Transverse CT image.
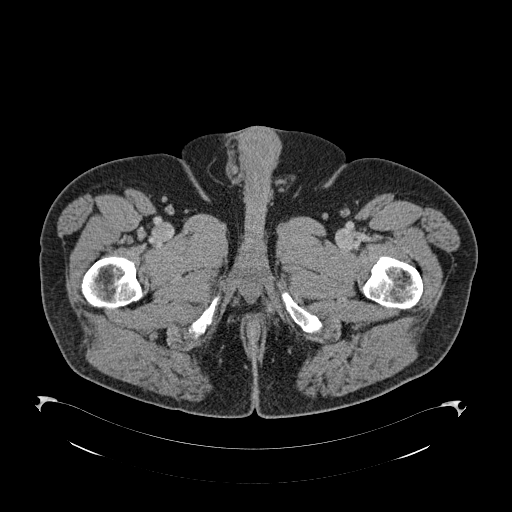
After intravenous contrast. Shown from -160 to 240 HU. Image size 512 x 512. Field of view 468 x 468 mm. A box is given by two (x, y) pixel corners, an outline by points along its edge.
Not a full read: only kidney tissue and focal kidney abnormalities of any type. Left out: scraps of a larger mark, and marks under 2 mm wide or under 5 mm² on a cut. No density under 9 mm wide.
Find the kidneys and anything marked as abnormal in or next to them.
This slice is about 28 cm below the level of the kidneys and shows no kidney.